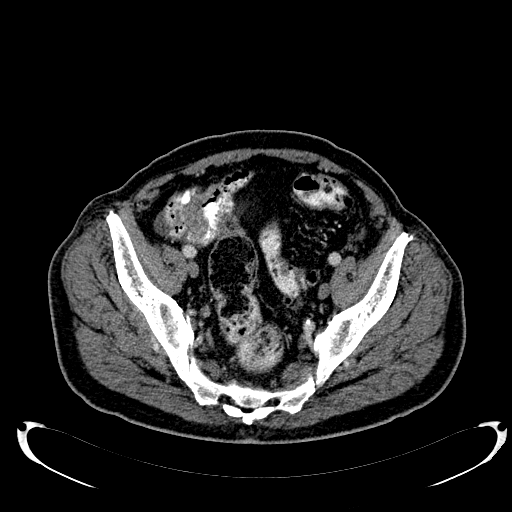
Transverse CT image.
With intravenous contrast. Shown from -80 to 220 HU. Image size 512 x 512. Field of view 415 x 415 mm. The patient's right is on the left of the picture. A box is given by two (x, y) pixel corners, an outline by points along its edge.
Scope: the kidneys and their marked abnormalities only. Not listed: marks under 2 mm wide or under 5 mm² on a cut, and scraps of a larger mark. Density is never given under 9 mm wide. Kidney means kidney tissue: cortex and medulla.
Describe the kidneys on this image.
No kidney is on this slice, which lies about 10 cm below the level of the kidneys.